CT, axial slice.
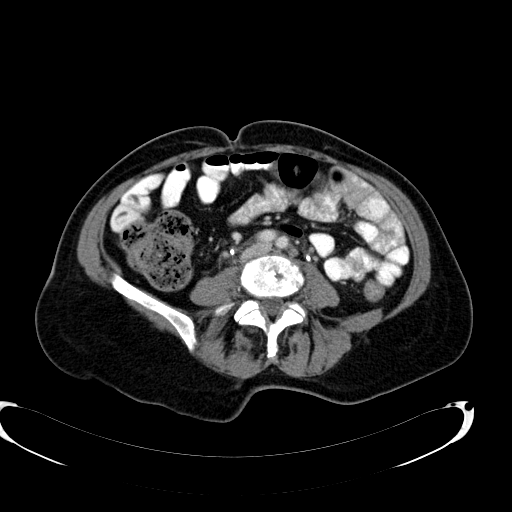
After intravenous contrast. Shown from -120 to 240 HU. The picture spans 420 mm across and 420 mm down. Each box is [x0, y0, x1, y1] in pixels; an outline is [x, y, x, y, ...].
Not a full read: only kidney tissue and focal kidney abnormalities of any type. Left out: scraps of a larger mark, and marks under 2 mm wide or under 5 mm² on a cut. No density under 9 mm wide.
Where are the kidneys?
The slice lies below the level of the kidneys, by about 3 cm; no kidney tissue is cut.
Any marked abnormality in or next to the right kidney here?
No.
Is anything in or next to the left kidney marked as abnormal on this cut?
No.